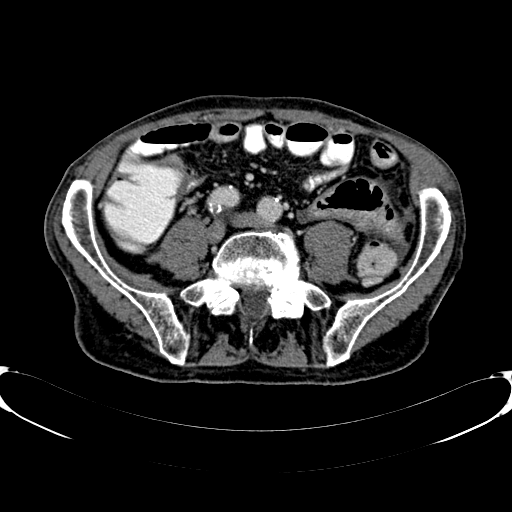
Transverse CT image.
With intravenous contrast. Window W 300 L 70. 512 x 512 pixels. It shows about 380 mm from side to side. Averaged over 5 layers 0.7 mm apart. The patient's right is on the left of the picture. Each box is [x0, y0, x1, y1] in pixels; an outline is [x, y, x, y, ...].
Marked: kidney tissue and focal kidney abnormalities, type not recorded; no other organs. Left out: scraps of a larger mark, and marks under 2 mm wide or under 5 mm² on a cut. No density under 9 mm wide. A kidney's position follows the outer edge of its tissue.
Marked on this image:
This slice is about 8 cm below the level of the kidneys and shows no kidney.